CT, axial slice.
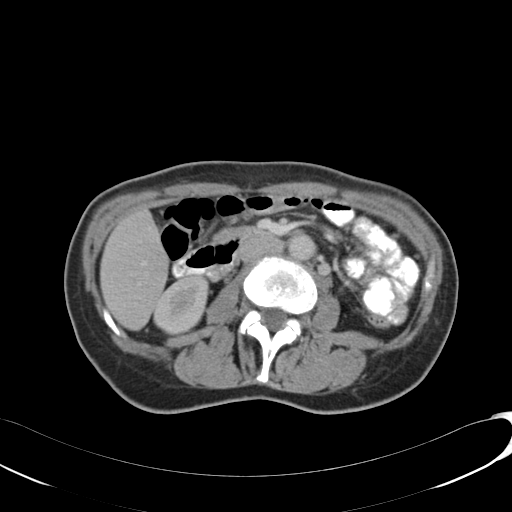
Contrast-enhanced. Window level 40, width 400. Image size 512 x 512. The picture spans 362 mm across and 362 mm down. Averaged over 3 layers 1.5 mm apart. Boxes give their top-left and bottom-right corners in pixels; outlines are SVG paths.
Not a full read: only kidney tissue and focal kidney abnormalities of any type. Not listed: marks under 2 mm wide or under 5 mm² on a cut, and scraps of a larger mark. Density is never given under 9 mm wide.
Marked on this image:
Right kidney tissue: outline M192 274H198L199 276L201 274L202 276H204L206 282L208 283V296L206 297L204 313L199 319L198 324L192 330L182 332L181 334L177 335L167 334L159 327H157L156 321L154 320L158 300L163 295L164 291L169 289L174 283L184 279L187 276H191Z, at the level of its lower third. No left kidney on this image.
No focal abnormality is marked in the right kidney on this image.